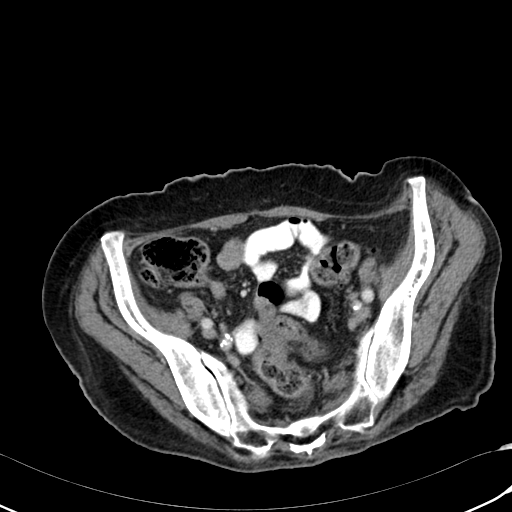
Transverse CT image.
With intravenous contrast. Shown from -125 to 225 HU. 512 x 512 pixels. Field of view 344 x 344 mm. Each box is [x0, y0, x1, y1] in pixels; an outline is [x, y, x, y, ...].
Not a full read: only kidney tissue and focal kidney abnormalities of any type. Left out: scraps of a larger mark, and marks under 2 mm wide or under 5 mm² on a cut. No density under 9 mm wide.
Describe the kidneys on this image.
The slice lies below the level of the kidneys, by roughly 9 cm; no kidney tissue is cut.